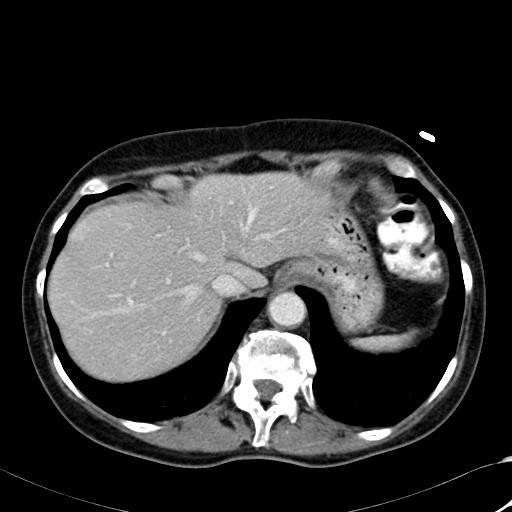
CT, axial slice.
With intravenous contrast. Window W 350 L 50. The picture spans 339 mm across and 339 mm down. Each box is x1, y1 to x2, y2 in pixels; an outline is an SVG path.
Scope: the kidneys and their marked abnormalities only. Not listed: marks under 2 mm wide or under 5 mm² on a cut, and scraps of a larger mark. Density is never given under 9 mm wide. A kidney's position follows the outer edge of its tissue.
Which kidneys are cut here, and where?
This slice is less than 3 cm above the level of the kidney and shows no kidney.
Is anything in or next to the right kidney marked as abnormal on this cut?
No.
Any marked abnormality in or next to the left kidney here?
No.